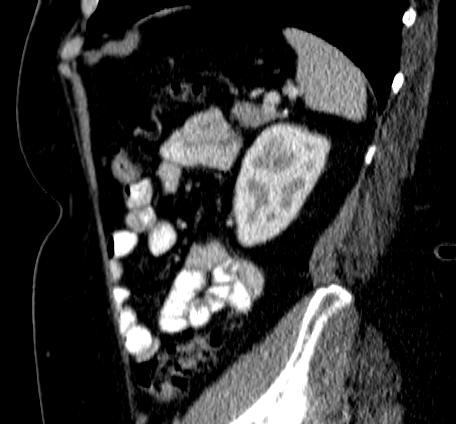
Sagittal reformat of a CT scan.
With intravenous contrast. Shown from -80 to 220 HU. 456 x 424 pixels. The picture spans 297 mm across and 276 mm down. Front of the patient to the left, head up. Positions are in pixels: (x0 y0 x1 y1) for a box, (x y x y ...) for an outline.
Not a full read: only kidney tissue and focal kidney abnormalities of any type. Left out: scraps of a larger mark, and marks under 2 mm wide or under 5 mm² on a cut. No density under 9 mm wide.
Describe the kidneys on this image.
The left renal parenchyma is at (232 121 332 249).
No focal abnormality is recorded in the left kidney on this cut.